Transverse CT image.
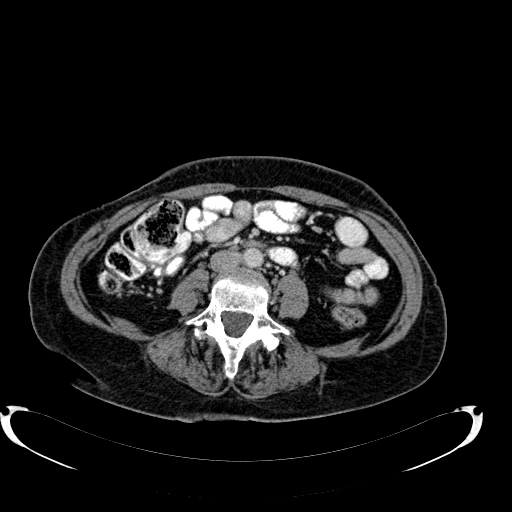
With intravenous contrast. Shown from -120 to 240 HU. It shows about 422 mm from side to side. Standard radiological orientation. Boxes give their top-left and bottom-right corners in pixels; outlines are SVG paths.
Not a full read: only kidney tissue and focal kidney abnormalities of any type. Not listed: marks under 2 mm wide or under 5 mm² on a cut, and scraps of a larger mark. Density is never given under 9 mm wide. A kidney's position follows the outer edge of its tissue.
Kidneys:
No kidney is on this slice, which lies roughly 3 cm below the level of the kidneys.